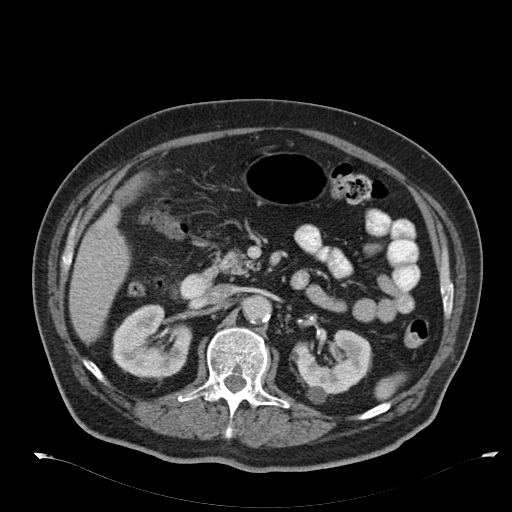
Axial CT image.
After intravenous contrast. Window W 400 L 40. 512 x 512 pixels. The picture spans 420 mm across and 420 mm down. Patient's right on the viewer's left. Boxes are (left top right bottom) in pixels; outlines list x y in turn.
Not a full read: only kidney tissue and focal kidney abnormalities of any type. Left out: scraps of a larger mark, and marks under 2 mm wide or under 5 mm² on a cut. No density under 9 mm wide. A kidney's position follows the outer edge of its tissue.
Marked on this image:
Right kidney tissue: outline (146 306 160 306 163 310 163 319 161 324 158 326 156 332 151 335 145 342 144 345 147 349 157 350 163 355 166 354 176 344 176 333 174 332 174 329 177 325 187 324 191 330 191 341 189 345 188 355 187 358 185 358 185 362 182 368 176 373 167 375 166 378 137 377 136 375 124 371 121 367 119 367 119 365 115 361 115 358 113 357 113 345 115 344 115 334 117 329 134 312), at the level of its middle third. Left kidney tissue: outline (338 330 347 330 348 332 355 333 360 335 362 338 366 339 369 345 371 346 371 363 369 364 367 373 356 385 352 386 350 389 342 391 341 393 328 394 327 390 322 386 310 386 301 377 296 362 299 360 300 357 298 353 294 351 294 347 300 341 307 341 310 344 311 353 315 357 318 365 326 368 332 368 336 364 342 362 344 359 344 353 340 350 335 349 333 346 334 334), at the level of its middle third.
Focal abnormality of the right kidney, at (173 349 181 357); only its edge is cut here.
0.9 x 0.8 cm focal abnormality of the left kidney, medial part, at (288 350 301 362).
1.9 x 1.7 cm focal abnormality of the left kidney, posteromedial part, outline (312 385 321 385 327 389 328 397 324 404 316 405 305 397 308 387); about 15 HU inside, darker than the nearby kidney tissue (about 125 HU).